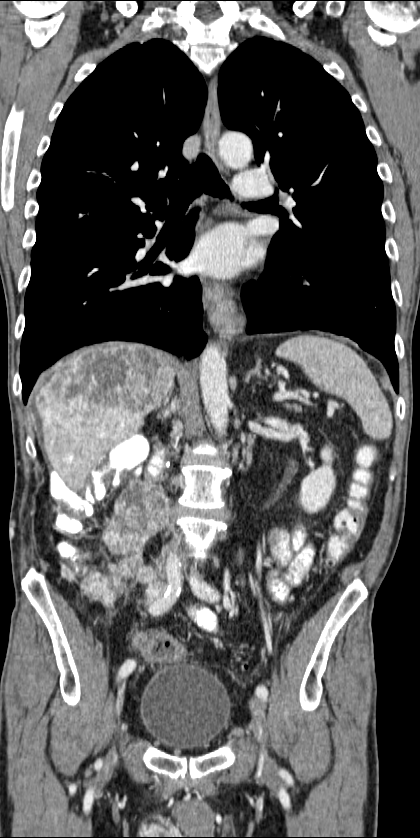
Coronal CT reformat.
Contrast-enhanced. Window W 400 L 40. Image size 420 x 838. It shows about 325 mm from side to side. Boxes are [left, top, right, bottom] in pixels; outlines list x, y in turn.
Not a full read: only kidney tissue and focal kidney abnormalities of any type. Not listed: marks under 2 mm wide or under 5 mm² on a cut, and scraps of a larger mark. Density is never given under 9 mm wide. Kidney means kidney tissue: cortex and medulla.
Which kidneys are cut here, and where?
The right kidney is not seen on this cut. Left kidney tissue: [298, 442, 337, 516].
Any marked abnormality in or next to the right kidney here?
No.
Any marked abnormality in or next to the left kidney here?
No. No focal lesion is recorded in the left kidney on this cut.